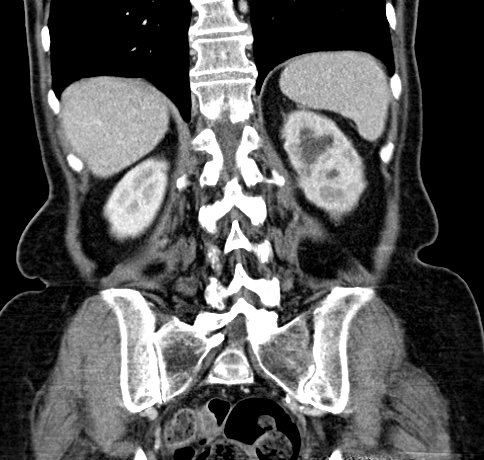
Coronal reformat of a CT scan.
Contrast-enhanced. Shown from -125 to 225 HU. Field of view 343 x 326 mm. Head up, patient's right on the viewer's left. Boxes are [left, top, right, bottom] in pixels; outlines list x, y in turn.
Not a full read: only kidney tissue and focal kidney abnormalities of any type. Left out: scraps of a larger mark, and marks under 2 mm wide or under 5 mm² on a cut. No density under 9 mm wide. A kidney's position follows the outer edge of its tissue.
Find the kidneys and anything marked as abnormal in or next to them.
The right renal parenchyma is at [103, 157, 169, 240]. Left kidney [282, 108, 367, 217].
No focal abnormality is marked in the left kidney on this image.